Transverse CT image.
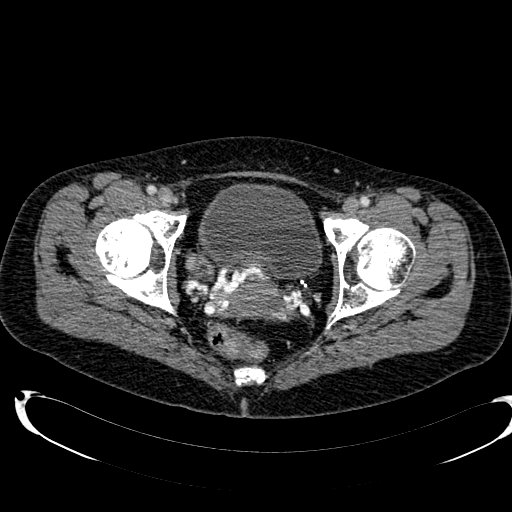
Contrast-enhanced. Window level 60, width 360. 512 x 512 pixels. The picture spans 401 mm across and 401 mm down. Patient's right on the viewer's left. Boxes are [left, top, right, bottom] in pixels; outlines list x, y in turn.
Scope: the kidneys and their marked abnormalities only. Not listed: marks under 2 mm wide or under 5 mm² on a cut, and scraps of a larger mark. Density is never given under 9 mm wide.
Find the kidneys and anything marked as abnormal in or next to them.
No kidney is on this slice, which lies roughly 13 cm below the level of the kidneys.